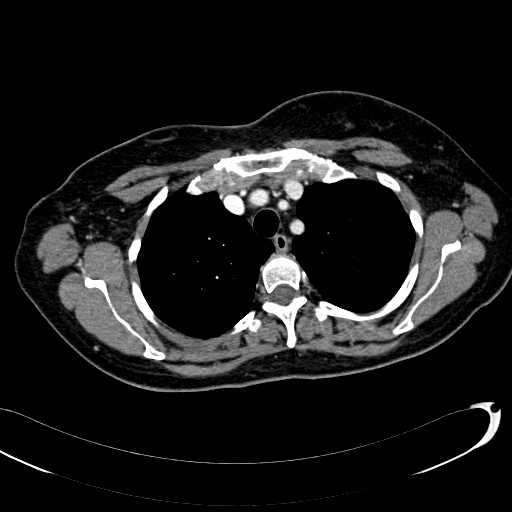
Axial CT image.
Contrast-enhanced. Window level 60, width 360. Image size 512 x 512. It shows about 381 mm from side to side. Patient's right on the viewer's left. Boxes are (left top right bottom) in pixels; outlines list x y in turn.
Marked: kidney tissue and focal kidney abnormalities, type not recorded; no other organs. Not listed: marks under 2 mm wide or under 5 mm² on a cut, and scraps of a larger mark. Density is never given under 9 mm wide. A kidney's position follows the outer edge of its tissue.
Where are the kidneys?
The slice lies above the level of the kidneys, by roughly 23 cm; no kidney tissue is cut.
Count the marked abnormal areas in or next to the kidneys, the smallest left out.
None.